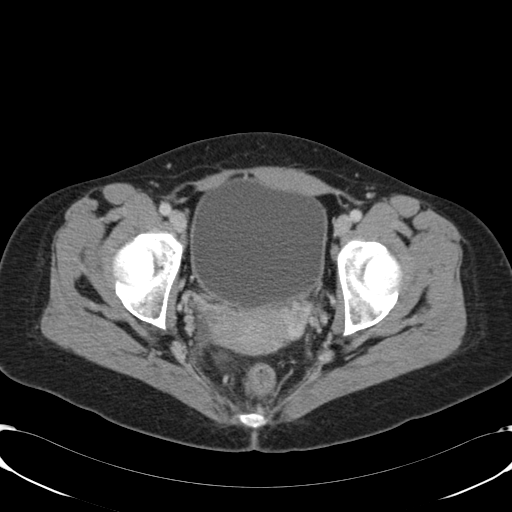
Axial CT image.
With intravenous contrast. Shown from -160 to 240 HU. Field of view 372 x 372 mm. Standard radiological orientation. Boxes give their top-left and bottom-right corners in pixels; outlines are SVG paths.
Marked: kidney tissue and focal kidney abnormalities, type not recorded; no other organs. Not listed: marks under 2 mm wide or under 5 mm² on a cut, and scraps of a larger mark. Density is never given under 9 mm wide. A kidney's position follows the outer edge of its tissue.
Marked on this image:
The slice lies below the level of the kidneys, by about 14 cm; no kidney tissue is cut.